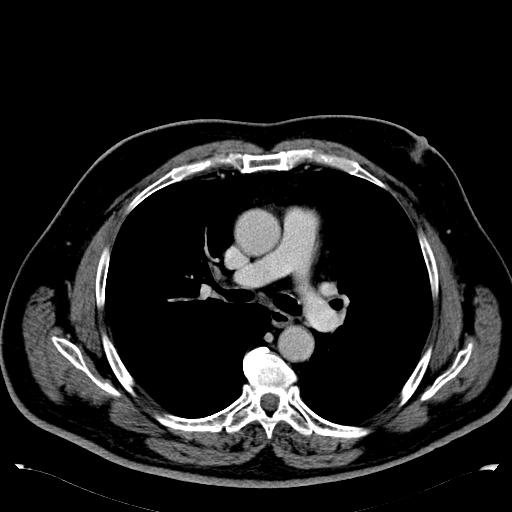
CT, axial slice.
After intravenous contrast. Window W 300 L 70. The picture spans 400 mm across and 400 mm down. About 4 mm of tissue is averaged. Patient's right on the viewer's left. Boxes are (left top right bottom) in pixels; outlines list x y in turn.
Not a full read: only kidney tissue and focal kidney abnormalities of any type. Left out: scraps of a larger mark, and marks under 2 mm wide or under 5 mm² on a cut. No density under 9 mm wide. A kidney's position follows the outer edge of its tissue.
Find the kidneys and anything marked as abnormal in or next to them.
No kidney is on this slice, which lies about 15 cm above the level of the kidneys.